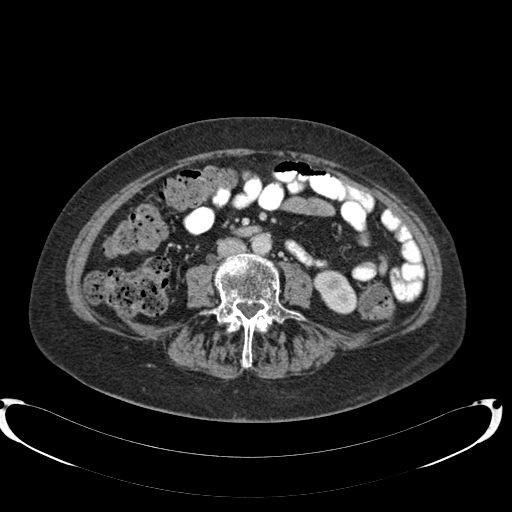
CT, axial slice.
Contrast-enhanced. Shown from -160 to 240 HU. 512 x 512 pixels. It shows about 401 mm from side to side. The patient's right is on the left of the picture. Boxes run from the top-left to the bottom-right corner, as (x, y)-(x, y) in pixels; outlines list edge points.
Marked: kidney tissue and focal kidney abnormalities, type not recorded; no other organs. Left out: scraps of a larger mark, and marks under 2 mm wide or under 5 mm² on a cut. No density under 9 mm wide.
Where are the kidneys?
The right kidney is not seen on this cut. Left kidney tissue: outline (327, 271) (336, 271) (339, 275) (349, 282) (351, 288) (354, 290) (356, 296) (356, 306) (351, 313) (342, 314) (329, 308) (324, 303) (320, 293) (315, 289) (315, 277) (319, 273); the slice crosses its lower pole.
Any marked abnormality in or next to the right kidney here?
No.
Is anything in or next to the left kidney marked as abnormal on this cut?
No. No focal lesion is recorded in the left kidney on this cut.